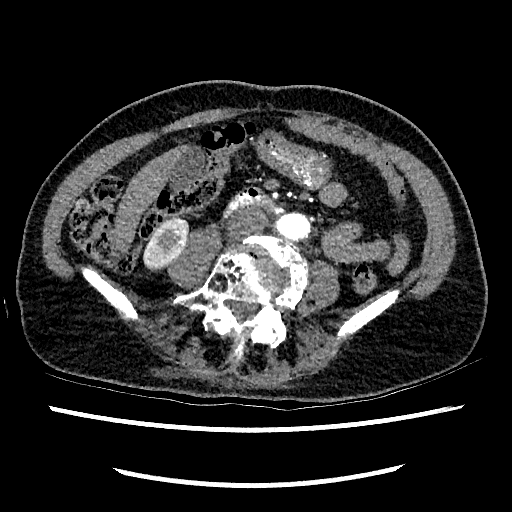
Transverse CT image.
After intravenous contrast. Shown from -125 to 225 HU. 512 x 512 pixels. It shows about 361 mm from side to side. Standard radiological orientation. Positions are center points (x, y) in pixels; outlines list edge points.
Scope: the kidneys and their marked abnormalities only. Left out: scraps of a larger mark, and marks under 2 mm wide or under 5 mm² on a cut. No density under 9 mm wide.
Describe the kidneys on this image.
Right kidney tissue: outline (169, 220) (185, 220) (188, 223) (188, 233) (185, 247) (182, 252) (168, 264) (163, 267) (151, 268) (147, 266) (145, 263) (144, 251) (158, 227), cut through its lower pole. The left kidney is not seen on this cut.
No focal abnormality is recorded in the right kidney on this cut.